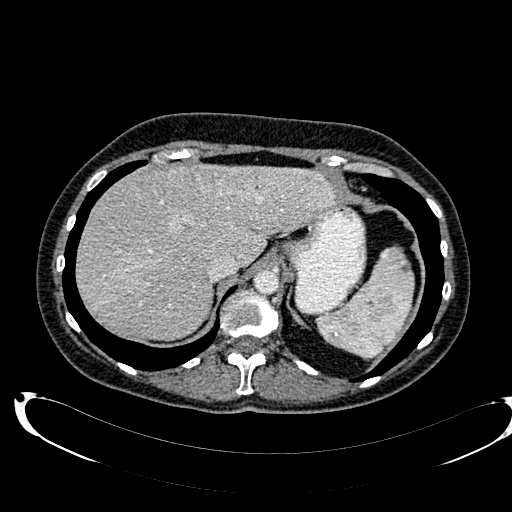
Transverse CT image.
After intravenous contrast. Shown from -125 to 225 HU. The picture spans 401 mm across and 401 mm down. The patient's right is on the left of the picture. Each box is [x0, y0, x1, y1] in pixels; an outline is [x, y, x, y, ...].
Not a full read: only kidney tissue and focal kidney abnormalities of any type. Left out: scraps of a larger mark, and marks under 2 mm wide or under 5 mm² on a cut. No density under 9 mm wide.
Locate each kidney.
This slice is less than 3 cm above the level of the kidneys and shows no kidney.
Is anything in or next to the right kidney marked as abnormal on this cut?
No.
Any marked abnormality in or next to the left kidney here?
No.